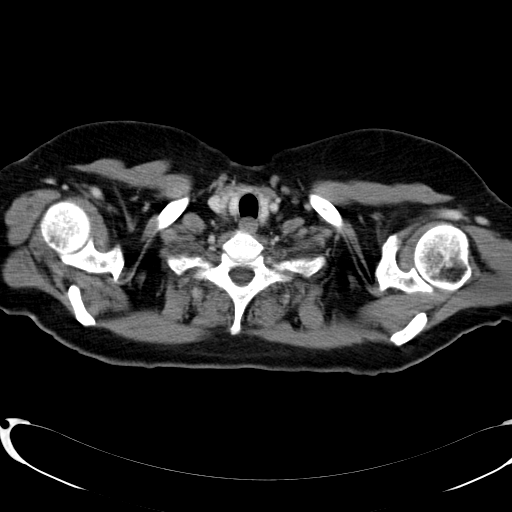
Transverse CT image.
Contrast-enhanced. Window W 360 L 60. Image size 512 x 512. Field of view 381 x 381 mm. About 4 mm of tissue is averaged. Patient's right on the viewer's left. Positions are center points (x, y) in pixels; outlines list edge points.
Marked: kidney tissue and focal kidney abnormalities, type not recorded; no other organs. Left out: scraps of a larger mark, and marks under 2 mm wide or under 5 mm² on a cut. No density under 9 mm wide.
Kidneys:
The slice lies above the level of the kidneys, by roughly 25 cm; no kidney tissue is cut.